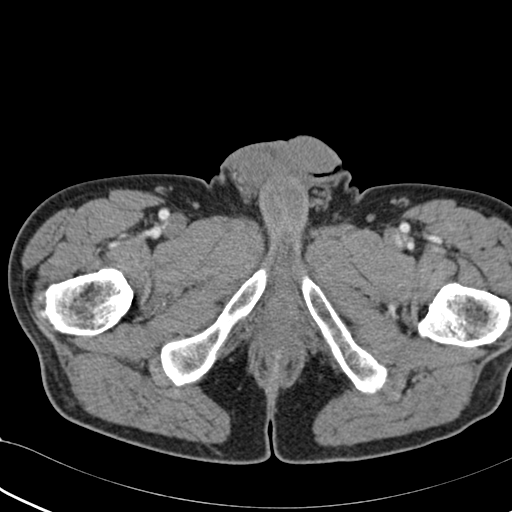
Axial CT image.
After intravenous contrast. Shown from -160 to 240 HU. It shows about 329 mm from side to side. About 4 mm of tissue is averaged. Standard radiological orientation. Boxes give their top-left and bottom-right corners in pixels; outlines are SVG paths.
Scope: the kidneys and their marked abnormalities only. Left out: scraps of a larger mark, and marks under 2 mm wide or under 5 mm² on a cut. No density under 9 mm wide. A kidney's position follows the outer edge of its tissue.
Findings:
No kidney is on this slice, which lies about 23 cm below the level of the kidney.